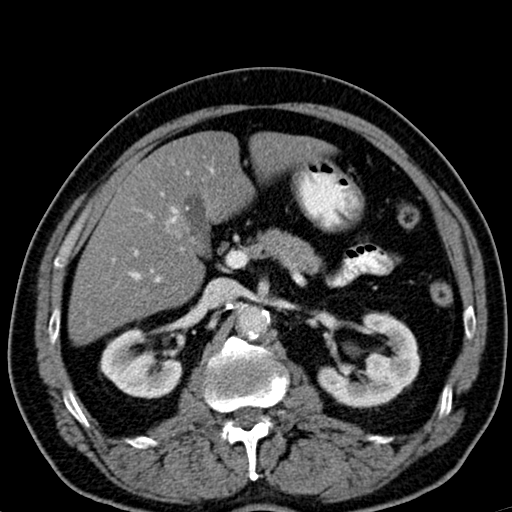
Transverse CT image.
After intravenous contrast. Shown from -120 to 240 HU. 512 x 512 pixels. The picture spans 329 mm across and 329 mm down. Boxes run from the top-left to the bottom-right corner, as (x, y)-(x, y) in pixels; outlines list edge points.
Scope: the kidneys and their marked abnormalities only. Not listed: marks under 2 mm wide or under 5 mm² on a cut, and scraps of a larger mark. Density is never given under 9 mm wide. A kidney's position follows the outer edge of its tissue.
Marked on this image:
Right kidney (99, 328)-(184, 399); the slice crosses its interpolar region. The left renal parenchyma is at (317, 312)-(422, 408), at the level of its interpolar region.
No focal abnormality is marked in the right kidney on this image.